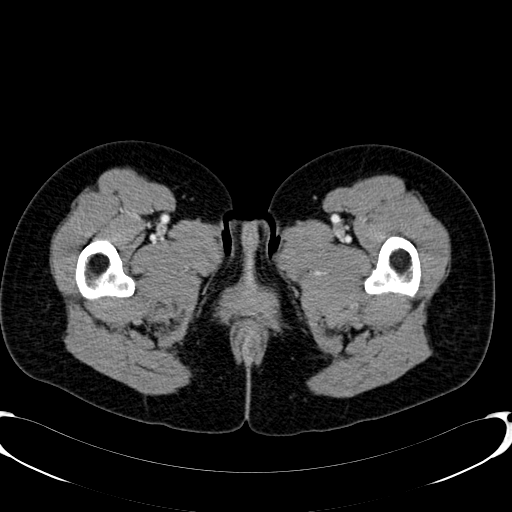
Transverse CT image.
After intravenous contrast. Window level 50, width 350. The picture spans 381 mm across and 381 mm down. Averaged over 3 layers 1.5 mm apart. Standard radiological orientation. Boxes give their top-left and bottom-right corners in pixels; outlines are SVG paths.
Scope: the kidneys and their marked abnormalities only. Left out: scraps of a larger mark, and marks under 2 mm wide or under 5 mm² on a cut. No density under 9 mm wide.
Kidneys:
The slice lies below the level of the kidneys, by about 25 cm; no kidney tissue is cut.